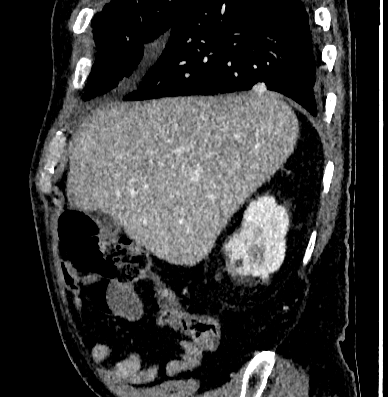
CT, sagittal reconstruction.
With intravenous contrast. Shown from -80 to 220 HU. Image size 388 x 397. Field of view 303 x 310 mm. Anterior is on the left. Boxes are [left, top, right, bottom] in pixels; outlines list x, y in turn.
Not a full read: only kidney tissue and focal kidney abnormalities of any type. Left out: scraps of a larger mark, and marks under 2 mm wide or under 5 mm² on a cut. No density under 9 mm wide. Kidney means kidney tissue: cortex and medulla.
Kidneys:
Right kidney tissue: outline [261, 197, 273, 197, 279, 205, 288, 210, 289, 225, 285, 236, 284, 259, 280, 266, 262, 283, 242, 284, 232, 281, 228, 277, 228, 269, 226, 266, 228, 240, 242, 224, 244, 214, 247, 211, 249, 204].
[{"finding": "abnormality", "kidney": "right", "notes": "seen only at its margin on this cut", "location": "[233, 258, 244, 268]"}]